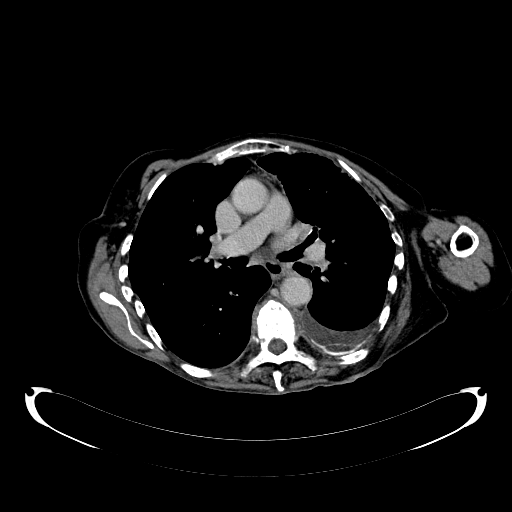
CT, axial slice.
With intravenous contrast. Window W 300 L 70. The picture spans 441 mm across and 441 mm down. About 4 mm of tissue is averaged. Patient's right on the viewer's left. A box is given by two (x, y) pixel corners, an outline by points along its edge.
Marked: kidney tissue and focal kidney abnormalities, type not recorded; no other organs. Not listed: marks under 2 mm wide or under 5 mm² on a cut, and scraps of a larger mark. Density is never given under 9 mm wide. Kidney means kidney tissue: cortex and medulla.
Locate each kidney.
This slice is roughly 12 cm above the level of the kidneys and shows no kidney.
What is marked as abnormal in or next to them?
None.